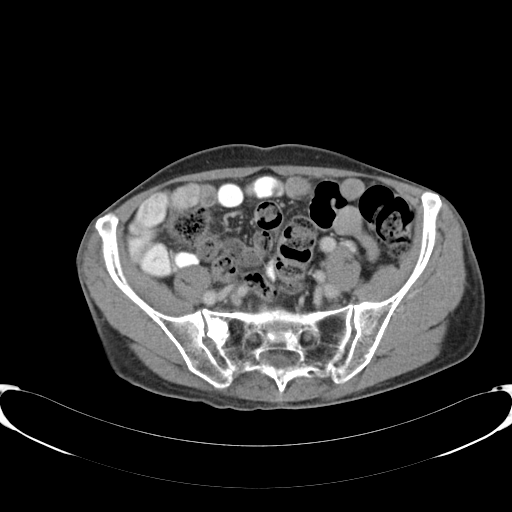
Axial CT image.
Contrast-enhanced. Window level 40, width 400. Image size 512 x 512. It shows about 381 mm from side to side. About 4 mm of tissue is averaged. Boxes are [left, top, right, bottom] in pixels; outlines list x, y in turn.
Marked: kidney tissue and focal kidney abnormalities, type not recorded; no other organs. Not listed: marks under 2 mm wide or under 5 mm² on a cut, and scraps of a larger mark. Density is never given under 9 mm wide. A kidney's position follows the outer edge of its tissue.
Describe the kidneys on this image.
This slice is roughly 5 cm below the level of the kidneys and shows no kidney.